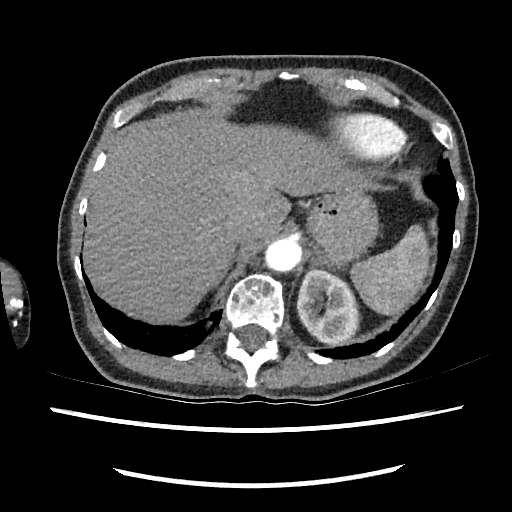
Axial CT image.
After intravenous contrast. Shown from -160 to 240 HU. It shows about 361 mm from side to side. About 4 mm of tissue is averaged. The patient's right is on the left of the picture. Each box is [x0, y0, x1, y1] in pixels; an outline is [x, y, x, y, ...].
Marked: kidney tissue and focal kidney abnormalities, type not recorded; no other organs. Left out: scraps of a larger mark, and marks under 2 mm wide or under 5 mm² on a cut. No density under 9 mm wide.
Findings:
No right kidney on this image. Left kidney tissue: outline [311, 271, 325, 271, 323, 273, 326, 274, 331, 274, 338, 278, 347, 286, 353, 296, 357, 309, 357, 328, 351, 336, 346, 339, 343, 339, 340, 343, 326, 343, 319, 340, 311, 333, 299, 316, 297, 303, 299, 300, 301, 285, 303, 282, 303, 278, 304, 279], at the level of its upper pole.
No focal abnormality is marked in the left kidney on this image.